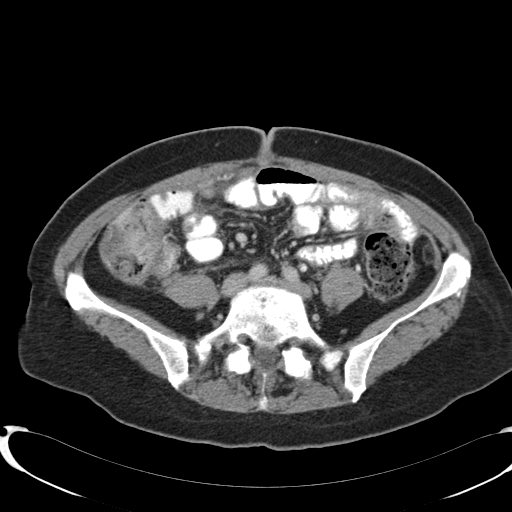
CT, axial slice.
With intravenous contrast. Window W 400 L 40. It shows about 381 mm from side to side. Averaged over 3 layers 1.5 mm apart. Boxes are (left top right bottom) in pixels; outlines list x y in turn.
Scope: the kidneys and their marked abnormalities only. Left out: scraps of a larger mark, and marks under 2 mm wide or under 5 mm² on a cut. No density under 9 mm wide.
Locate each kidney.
This slice is roughly 3 cm below the level of the kidneys and shows no kidney.
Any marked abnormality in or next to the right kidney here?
No.
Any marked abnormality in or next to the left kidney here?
No.